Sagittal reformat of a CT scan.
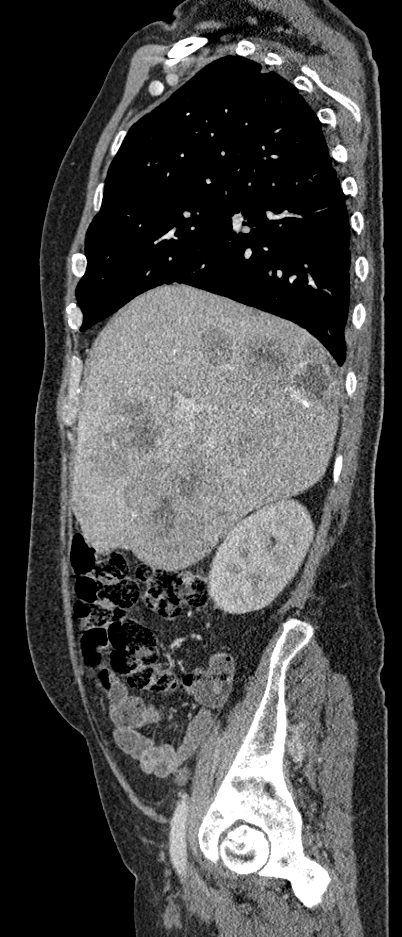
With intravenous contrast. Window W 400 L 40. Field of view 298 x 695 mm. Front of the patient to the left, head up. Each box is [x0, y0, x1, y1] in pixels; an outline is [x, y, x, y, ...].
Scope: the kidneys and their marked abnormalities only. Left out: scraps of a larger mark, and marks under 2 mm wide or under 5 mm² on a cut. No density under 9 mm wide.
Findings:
The right renal parenchyma is at [207, 500, 317, 615].
No focal abnormality is marked in the right kidney on this image.